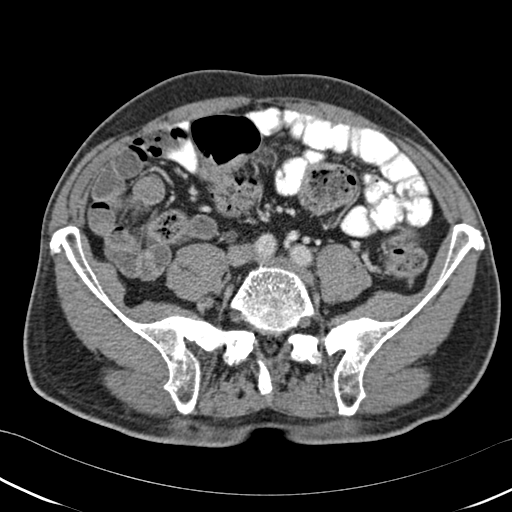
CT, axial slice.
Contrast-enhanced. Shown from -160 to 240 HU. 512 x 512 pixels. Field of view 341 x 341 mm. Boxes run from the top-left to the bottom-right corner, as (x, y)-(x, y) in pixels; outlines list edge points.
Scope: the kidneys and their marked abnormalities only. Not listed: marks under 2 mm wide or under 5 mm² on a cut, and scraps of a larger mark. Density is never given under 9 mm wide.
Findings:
This slice is roughly 6 cm below the level of the kidneys and shows no kidney.